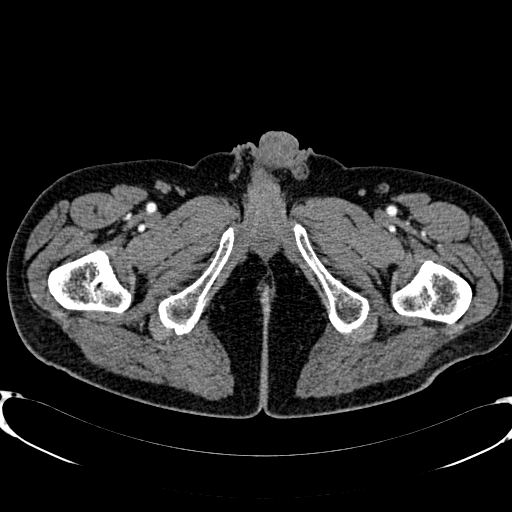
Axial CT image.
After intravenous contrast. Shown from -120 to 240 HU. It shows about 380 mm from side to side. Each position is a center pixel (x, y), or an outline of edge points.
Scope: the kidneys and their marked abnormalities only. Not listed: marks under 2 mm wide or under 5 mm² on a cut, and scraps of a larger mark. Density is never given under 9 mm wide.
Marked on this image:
No kidney is on this slice, which lies roughly 25 cm below the level of the kidneys.